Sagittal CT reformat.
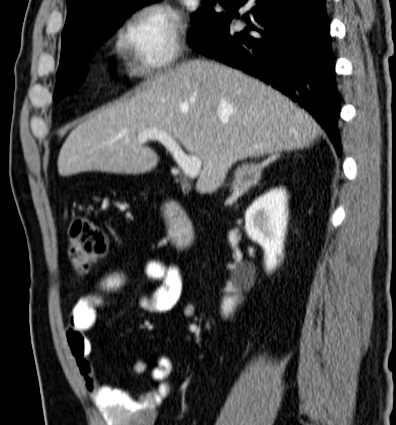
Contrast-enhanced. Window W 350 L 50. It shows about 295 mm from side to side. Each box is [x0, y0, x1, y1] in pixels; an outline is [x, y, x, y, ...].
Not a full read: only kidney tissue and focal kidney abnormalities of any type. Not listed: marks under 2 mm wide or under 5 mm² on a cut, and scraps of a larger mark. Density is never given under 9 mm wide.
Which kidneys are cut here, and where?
Right kidney tissue: in two parts, outline [225, 298, 234, 298, 236, 300, 236, 304, 234, 306, 233, 311, 227, 316, 224, 315, 222, 311, 222, 303] and outline [274, 189, 283, 189, 286, 193, 287, 224, 283, 244, 283, 254, 279, 254, 277, 256, 276, 258, 280, 261, 277, 267, 270, 270, 267, 267, 264, 250, 258, 244, 251, 240, 245, 231, 245, 214, 256, 200].
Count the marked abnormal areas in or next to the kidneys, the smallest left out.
One.
- Lesion of the right kidney, at [275, 253, 283, 261]; smaller than 5 mm in this plane.